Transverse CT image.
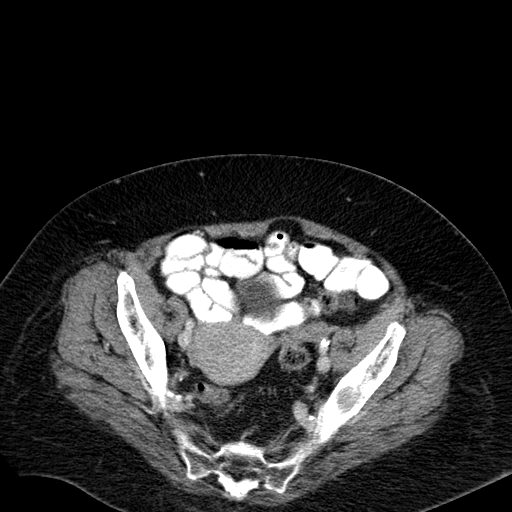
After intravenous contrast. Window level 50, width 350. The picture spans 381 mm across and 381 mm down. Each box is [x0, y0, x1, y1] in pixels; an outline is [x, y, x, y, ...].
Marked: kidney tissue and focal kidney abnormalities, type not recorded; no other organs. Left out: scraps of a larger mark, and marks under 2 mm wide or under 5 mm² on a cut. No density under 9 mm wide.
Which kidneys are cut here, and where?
No kidney is on this slice, which lies roughly 10 cm below the level of the kidneys.
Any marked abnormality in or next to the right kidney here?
No.
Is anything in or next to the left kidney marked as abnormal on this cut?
No.